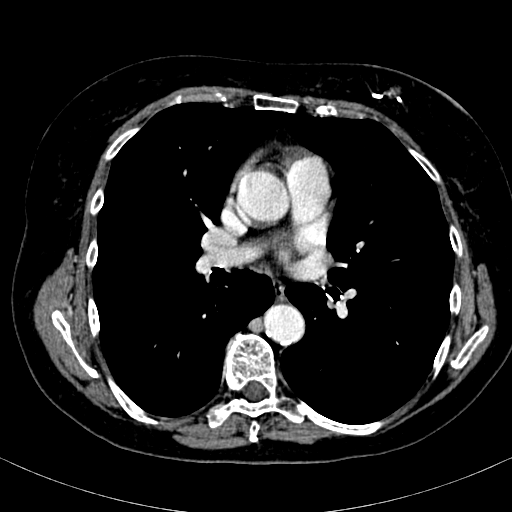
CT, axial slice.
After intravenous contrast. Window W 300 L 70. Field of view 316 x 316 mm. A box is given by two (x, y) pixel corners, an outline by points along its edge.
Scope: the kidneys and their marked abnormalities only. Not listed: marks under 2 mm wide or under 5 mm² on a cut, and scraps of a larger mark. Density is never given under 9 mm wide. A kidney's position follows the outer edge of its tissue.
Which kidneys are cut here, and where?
No kidney is on this slice, which lies roughly 7 cm above the level of the kidneys.
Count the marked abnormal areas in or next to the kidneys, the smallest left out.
None.